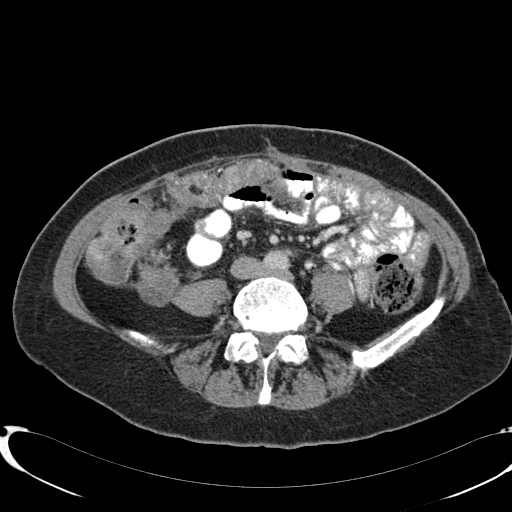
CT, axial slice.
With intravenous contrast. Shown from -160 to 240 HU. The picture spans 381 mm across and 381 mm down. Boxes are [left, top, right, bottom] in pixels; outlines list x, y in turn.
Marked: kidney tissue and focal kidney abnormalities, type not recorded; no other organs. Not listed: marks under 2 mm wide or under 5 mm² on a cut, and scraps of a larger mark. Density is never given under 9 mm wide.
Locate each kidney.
This slice is less than 3 cm below the level of the kidneys and shows no kidney.
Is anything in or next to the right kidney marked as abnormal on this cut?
No.
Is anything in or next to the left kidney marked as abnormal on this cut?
No.